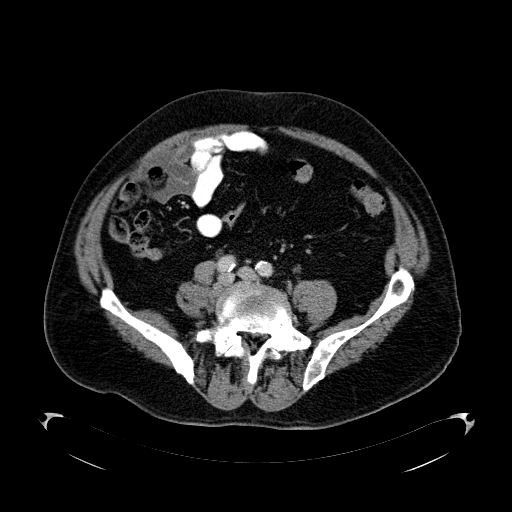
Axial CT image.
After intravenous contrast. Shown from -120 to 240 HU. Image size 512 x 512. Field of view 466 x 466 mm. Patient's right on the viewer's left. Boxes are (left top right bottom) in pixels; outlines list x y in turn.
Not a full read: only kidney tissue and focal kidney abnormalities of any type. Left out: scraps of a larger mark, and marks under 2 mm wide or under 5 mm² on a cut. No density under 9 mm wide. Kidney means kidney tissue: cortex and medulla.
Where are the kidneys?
The slice lies below the level of the kidneys, by roughly 7 cm; no kidney tissue is cut.
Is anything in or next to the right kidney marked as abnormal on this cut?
No.
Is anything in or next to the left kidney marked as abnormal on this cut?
No.